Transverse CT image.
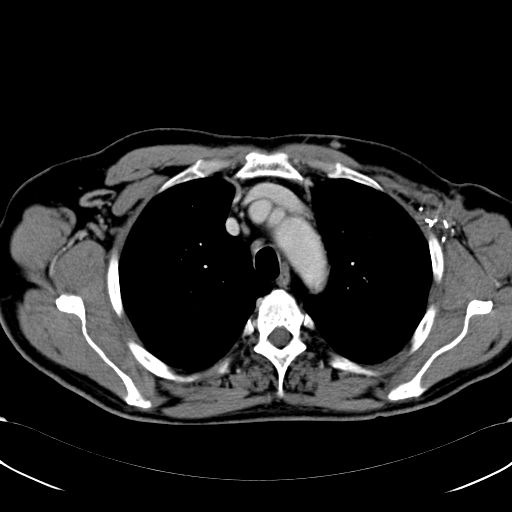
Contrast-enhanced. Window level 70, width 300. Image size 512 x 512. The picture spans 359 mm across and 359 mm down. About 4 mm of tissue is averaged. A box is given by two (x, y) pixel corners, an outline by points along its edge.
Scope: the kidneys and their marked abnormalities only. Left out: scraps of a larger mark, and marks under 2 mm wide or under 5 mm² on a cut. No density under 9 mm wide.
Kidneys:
The slice lies above the level of the kidneys, by about 23 cm; no kidney tissue is cut.